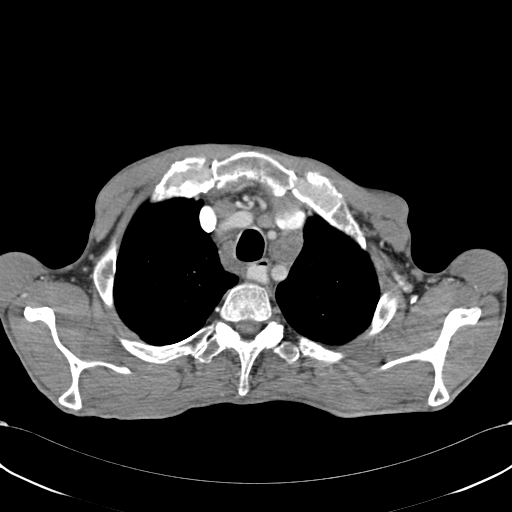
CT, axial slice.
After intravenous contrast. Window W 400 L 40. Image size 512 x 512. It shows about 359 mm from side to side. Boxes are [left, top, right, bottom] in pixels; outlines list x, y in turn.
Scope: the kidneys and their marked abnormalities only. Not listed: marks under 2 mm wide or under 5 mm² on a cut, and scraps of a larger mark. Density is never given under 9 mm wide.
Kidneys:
This slice is roughly 27 cm above the level of the kidney and shows no kidney.